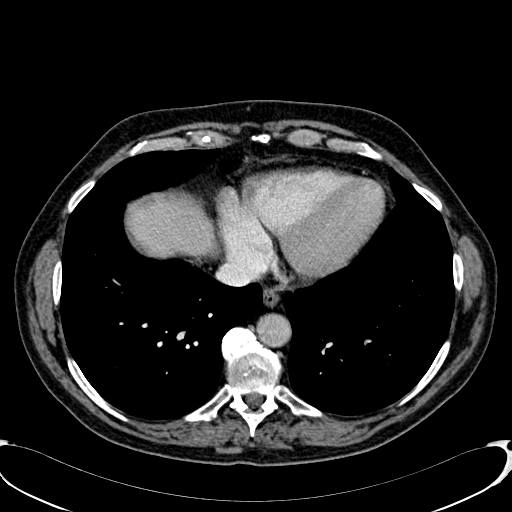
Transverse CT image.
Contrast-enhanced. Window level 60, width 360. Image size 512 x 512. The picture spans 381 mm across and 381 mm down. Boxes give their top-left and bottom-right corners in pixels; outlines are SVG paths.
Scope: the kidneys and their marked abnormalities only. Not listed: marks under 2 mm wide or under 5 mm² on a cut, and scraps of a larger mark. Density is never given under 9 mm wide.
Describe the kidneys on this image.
No kidney is on this slice, which lies roughly 9 cm above the level of the kidneys.